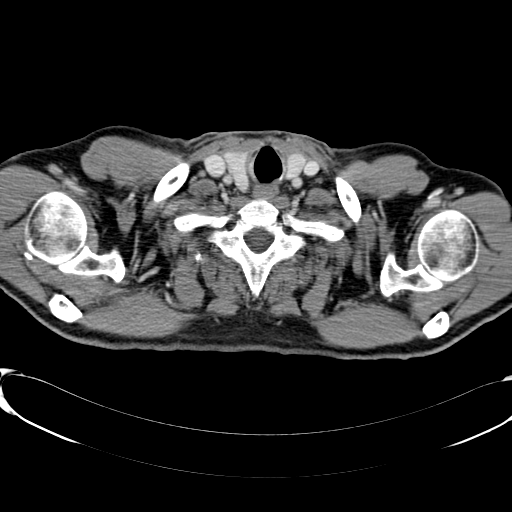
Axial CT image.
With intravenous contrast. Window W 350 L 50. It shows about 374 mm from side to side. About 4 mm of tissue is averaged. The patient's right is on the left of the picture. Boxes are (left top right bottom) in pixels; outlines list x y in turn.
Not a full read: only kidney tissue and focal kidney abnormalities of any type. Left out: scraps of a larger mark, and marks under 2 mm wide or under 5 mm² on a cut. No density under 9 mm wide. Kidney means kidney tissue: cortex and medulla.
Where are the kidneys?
No kidney is on this slice, which lies roughly 27 cm above the level of the kidneys.
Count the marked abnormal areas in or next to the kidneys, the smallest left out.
None.